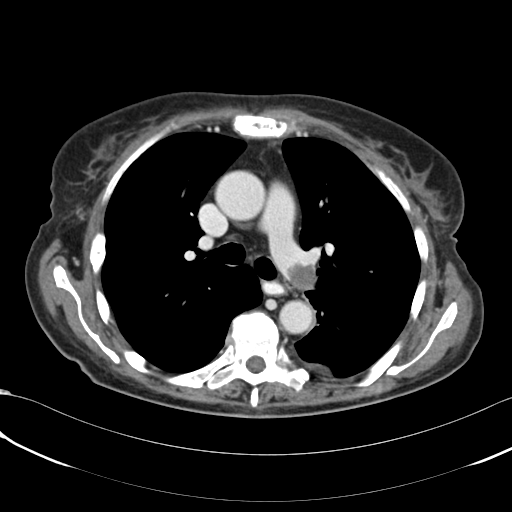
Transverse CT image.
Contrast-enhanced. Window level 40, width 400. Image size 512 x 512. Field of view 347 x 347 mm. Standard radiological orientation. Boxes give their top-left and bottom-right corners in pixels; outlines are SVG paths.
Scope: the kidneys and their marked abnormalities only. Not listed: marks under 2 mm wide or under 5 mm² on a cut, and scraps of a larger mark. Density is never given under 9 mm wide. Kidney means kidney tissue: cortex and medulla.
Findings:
The slice lies above the level of the kidneys, by about 13 cm; no kidney tissue is cut.